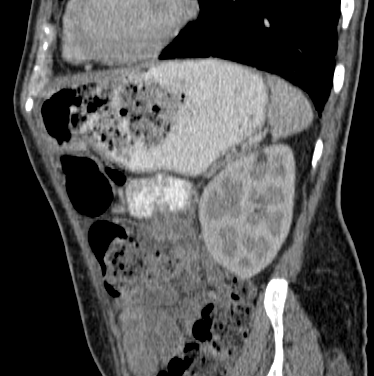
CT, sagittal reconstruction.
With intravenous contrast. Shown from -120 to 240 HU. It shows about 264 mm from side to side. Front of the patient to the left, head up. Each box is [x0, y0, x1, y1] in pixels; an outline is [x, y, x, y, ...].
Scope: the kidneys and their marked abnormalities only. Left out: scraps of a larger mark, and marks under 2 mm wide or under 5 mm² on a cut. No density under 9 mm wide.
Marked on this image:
Left kidney tissue: outline [273, 144, 288, 144, 288, 147, 291, 149, 293, 156, 295, 158, 294, 162, 296, 164, 296, 193, 293, 205, 291, 229, 289, 235, 265, 269, 252, 278, 239, 278, 237, 276, 234, 276, 219, 263, 218, 260, 206, 248, 203, 242, 203, 230, 199, 223, 199, 202, 201, 200, 203, 191, 218, 172, 232, 163, 238, 161, 247, 153, 250, 153, 252, 151, 256, 151, 257, 153, 255, 164, 265, 165, 268, 160, 268, 158, 265, 153, 265, 147, 271, 146].
- The left kidney has a lesion of 13 by 10 mm, at [254, 148, 269, 166]; mean about 15 HU, close to water in density, darker than the nearby kidney tissue (about 90 HU).